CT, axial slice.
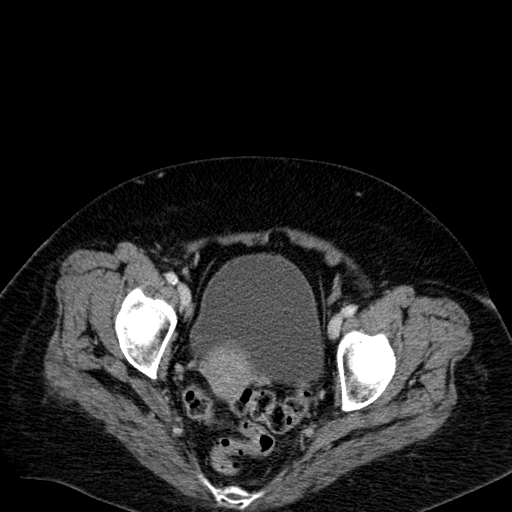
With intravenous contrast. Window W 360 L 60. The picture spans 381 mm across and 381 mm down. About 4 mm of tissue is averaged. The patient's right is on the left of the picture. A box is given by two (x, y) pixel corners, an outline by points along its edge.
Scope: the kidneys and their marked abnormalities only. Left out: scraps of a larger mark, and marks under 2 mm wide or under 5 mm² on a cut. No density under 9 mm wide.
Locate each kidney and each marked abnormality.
This slice is roughly 13 cm below the level of the kidneys and shows no kidney.